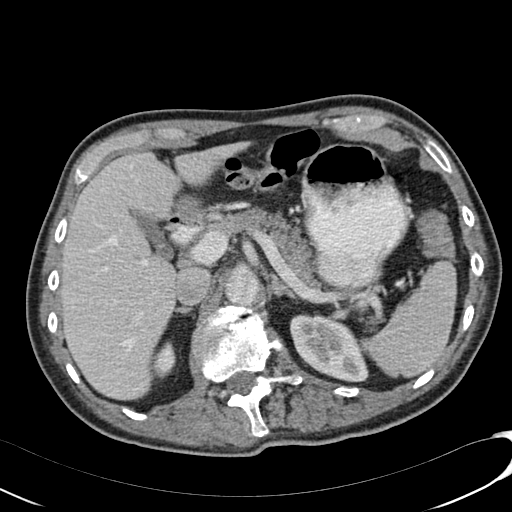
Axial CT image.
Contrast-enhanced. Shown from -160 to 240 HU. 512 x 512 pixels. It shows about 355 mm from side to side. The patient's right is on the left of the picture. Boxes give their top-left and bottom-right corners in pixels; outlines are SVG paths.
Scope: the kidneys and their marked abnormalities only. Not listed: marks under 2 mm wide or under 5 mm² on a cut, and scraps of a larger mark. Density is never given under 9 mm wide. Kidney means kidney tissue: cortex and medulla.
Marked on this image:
Right kidney tissue: outline M165 346H170L173 349L175 355V361L173 365L165 374L159 375L157 373V358L159 356L161 350Z, at the level of its upper pole. Left kidney tissue: outline M297 316H307L313 320H314L316 317H321L327 319L332 323L341 324L347 327L357 340L359 350L367 364V378L363 381H345L338 379L334 376H329L322 372H319L311 367L298 355L294 341L291 337V321Z, at the level of its upper pole.
No focal lesion is recorded in either kidney on this cut.